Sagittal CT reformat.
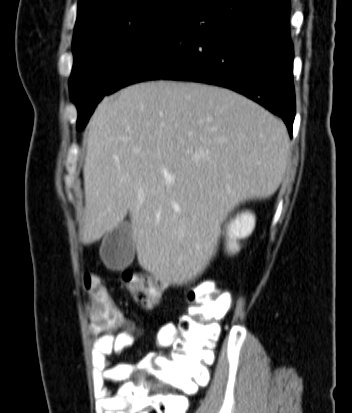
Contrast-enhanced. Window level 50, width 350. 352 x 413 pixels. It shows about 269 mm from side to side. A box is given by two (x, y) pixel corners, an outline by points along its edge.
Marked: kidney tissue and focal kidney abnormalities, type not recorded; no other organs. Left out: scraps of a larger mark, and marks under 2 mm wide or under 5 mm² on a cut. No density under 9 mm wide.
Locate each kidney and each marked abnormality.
Right kidney tissue: (223, 209)-(257, 255).
No focal abnormality is marked in the right kidney on this image.